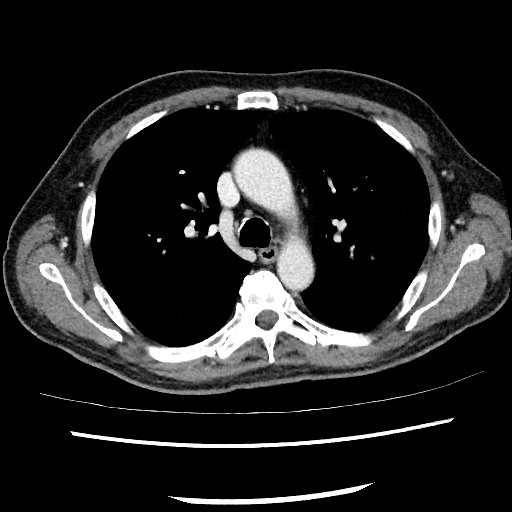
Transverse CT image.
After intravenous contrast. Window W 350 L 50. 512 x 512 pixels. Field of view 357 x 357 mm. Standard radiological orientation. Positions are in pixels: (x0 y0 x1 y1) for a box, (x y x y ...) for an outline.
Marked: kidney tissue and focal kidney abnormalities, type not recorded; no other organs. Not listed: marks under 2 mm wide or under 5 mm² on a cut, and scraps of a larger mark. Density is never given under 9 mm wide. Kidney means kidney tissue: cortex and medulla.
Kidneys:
This slice is about 17 cm above the level of the kidneys and shows no kidney.